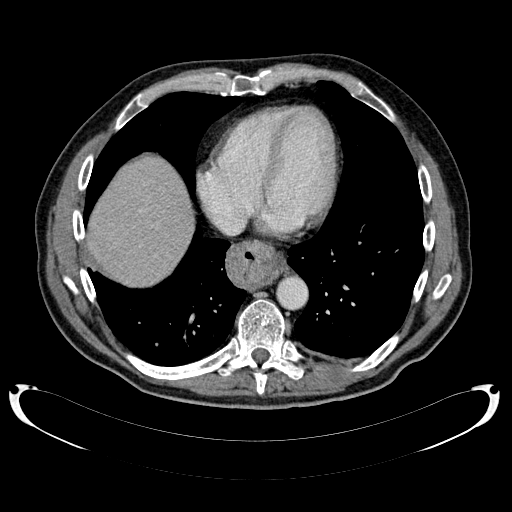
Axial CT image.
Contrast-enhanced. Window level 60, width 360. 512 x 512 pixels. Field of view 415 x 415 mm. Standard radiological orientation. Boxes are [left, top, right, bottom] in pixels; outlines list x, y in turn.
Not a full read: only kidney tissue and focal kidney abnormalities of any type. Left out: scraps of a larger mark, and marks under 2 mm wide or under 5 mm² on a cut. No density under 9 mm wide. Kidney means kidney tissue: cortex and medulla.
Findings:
This slice is roughly 8 cm above the level of the kidneys and shows no kidney.